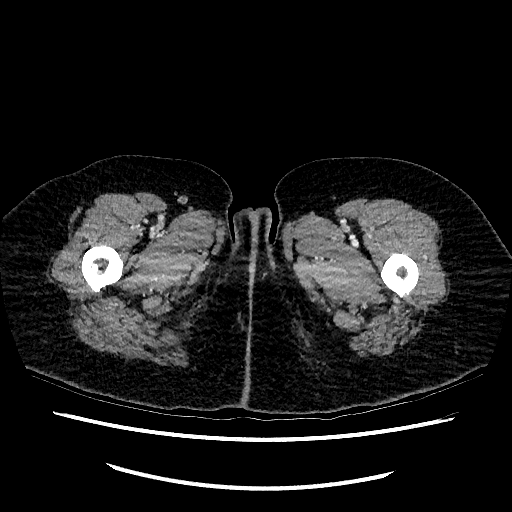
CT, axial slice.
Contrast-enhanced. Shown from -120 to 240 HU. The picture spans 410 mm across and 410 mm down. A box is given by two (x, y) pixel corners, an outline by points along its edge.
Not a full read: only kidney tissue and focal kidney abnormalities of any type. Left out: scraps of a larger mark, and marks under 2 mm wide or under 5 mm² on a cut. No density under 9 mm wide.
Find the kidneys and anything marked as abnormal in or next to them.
The slice lies below the level of the kidneys, by about 21 cm; no kidney tissue is cut.